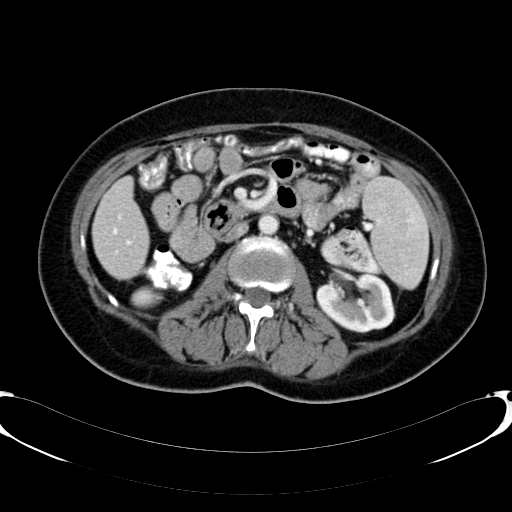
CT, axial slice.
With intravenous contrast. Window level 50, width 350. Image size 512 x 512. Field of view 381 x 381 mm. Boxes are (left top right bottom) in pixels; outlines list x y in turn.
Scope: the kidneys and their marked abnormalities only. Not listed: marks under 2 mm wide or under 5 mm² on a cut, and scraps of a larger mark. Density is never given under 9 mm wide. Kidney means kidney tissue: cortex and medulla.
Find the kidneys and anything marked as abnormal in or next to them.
Right kidney (129 286 163 310), at the level of its lower pole. Left kidney tissue: (314 273 396 334); the slice crosses its mid portion.
No abnormality is recorded in either kidney on this cut.